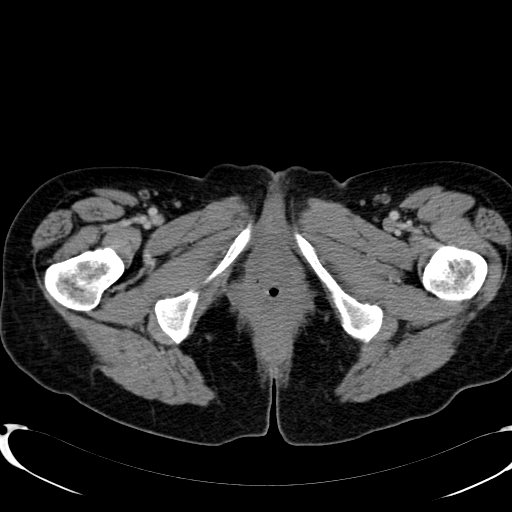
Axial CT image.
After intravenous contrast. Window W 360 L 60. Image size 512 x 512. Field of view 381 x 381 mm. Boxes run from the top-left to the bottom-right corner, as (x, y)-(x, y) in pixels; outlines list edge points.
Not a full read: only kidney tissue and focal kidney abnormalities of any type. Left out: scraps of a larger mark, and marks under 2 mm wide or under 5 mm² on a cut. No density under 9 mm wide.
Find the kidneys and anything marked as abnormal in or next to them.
This slice is roughly 20 cm below the level of the kidneys and shows no kidney.